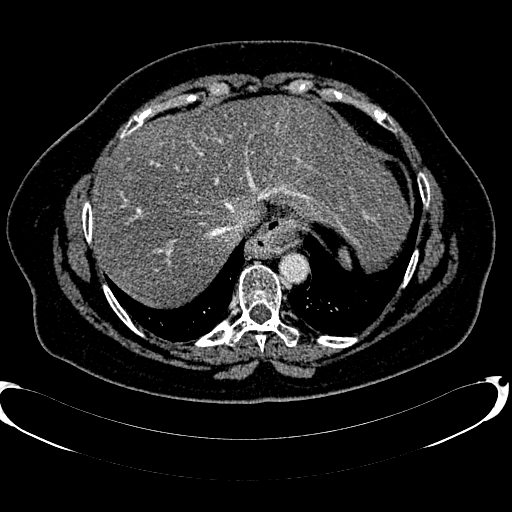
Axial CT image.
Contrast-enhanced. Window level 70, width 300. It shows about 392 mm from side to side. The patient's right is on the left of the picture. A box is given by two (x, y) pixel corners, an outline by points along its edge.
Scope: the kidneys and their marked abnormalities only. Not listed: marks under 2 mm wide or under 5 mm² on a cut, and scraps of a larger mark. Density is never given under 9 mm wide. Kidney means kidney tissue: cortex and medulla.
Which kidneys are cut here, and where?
The slice lies above the level of the kidneys, by roughly 6 cm; no kidney tissue is cut.
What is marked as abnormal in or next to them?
None.